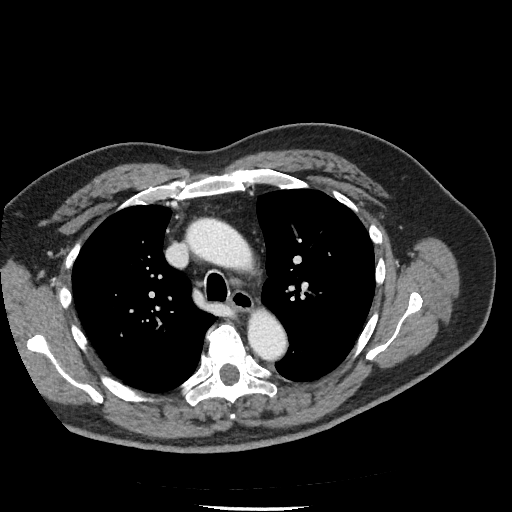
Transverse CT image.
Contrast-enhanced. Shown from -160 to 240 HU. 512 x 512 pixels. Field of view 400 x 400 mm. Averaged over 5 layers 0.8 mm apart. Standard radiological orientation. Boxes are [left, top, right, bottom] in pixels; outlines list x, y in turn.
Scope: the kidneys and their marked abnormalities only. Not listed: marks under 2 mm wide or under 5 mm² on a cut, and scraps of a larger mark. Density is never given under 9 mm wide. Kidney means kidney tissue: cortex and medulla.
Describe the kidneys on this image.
The slice lies above the level of the kidney, by roughly 16 cm; no kidney tissue is cut.